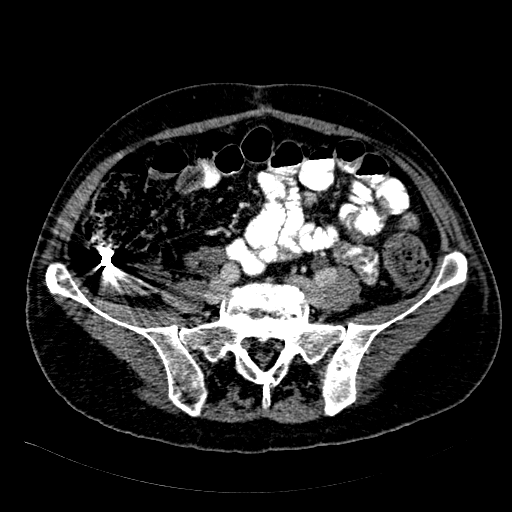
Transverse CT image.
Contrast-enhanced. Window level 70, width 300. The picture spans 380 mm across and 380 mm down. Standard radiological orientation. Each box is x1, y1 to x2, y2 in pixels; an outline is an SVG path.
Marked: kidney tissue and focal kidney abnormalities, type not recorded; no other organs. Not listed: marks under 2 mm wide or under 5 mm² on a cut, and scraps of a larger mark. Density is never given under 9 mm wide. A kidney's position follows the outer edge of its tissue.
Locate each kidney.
The slice lies below the level of the kidneys, by roughly 4 cm; no kidney tissue is cut.
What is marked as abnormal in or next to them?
None.